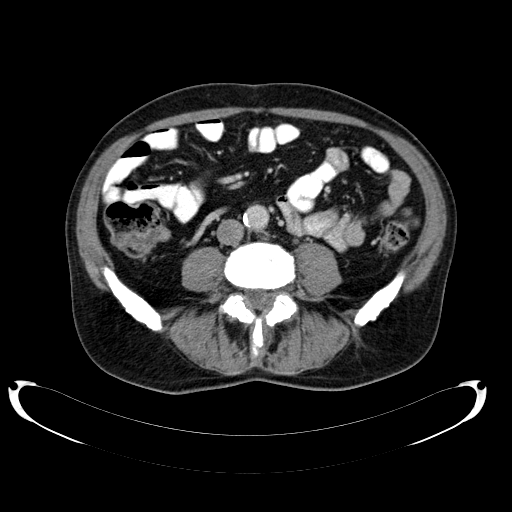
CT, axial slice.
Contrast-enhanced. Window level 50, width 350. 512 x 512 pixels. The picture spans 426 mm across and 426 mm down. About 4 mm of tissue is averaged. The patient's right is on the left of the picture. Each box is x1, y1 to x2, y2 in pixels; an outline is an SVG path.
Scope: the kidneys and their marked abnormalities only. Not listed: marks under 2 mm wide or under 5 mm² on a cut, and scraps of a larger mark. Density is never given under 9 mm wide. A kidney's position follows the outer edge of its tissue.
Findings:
The slice lies below the level of the kidneys, by less than 3 cm; no kidney tissue is cut.